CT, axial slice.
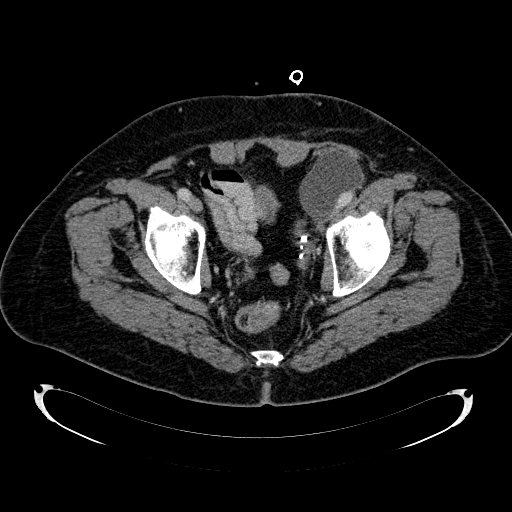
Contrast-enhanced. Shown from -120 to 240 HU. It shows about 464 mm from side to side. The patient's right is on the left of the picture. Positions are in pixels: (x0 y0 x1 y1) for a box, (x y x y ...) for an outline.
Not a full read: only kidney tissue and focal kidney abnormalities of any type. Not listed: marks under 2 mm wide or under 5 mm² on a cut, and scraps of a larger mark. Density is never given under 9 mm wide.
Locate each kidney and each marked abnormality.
No kidney is on this slice, which lies about 16 cm below the level of the kidneys.